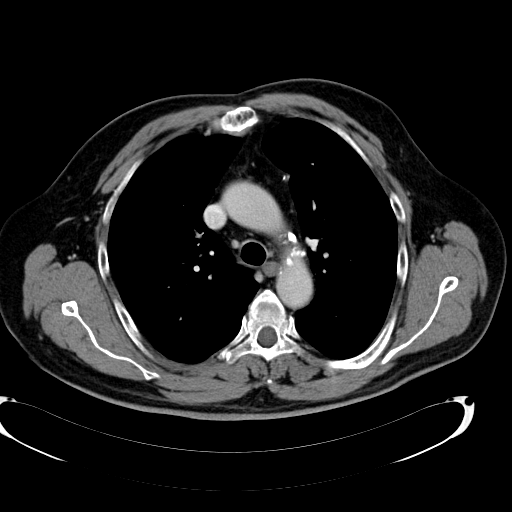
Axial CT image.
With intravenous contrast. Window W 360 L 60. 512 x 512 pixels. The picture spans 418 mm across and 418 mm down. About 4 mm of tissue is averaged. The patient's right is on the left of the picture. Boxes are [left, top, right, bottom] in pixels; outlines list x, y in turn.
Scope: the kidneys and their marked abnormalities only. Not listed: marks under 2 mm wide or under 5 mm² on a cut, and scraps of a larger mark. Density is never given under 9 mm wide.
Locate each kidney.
This slice is about 19 cm above the level of the kidneys and shows no kidney.
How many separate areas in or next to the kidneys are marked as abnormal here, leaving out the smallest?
None.